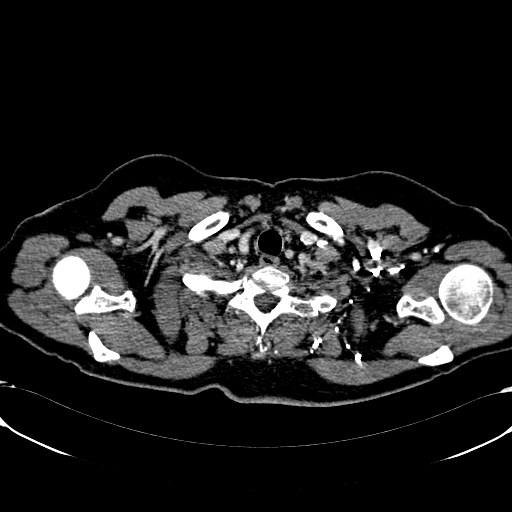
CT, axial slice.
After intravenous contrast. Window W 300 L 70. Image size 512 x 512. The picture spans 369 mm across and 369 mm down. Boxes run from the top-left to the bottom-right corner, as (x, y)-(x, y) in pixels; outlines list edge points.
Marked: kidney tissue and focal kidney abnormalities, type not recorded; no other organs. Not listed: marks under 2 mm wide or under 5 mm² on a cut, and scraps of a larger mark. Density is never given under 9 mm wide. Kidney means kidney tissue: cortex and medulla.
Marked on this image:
This slice is roughly 24 cm above the level of the kidneys and shows no kidney.